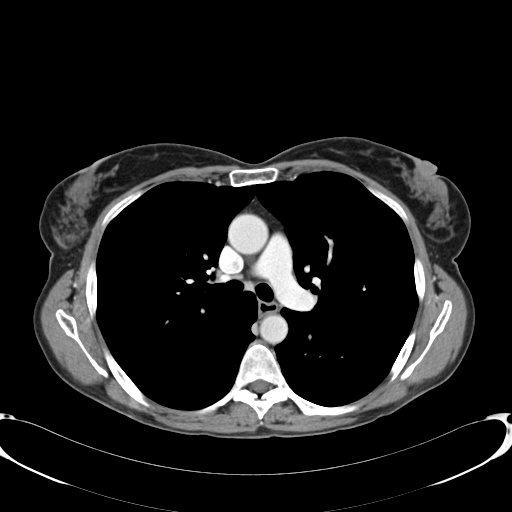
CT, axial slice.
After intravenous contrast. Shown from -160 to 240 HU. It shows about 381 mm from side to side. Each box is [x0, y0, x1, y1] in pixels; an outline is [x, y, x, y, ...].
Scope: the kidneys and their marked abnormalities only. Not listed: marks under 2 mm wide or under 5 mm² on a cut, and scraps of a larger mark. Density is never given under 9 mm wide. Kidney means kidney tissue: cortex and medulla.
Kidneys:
The slice lies above the level of the kidneys, by about 16 cm; no kidney tissue is cut.